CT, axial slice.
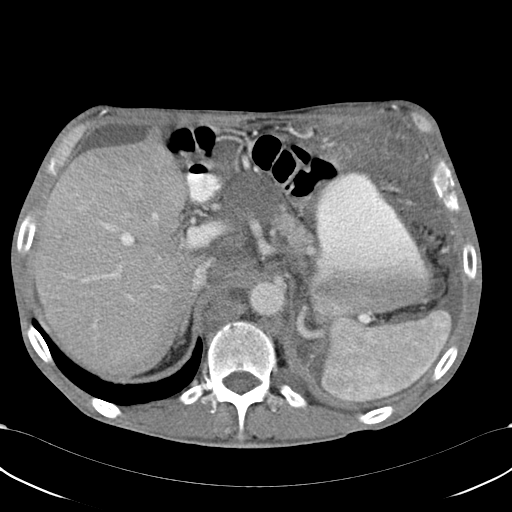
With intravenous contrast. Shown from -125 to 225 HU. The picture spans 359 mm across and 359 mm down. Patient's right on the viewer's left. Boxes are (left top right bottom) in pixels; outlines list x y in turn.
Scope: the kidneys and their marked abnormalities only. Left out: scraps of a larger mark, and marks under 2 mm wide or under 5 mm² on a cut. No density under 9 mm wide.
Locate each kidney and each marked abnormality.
No kidney is on this slice, which lies less than 3 cm above the level of the kidney.